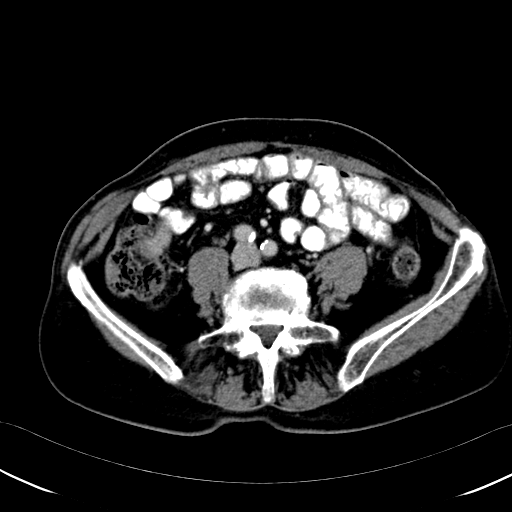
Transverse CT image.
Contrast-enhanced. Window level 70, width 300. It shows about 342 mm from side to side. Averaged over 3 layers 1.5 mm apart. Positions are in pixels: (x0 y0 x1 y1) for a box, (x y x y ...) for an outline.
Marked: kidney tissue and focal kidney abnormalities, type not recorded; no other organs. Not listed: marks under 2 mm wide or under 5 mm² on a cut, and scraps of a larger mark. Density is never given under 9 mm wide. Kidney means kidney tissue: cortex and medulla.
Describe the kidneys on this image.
The slice lies below the level of the kidneys, by less than 3 cm; no kidney tissue is cut.